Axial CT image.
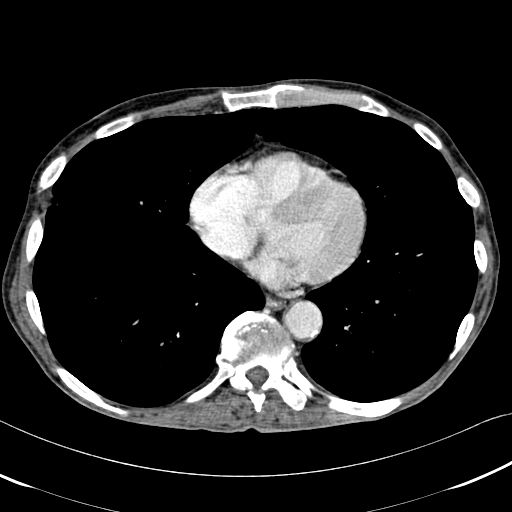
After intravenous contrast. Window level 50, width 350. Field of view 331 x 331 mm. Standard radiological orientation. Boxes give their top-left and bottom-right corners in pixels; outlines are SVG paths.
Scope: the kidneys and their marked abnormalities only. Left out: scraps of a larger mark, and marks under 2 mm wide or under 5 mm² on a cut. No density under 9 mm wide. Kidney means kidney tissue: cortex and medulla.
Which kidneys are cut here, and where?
The slice lies above the level of the kidneys, by about 6 cm; no kidney tissue is cut.
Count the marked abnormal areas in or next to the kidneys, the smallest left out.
None.